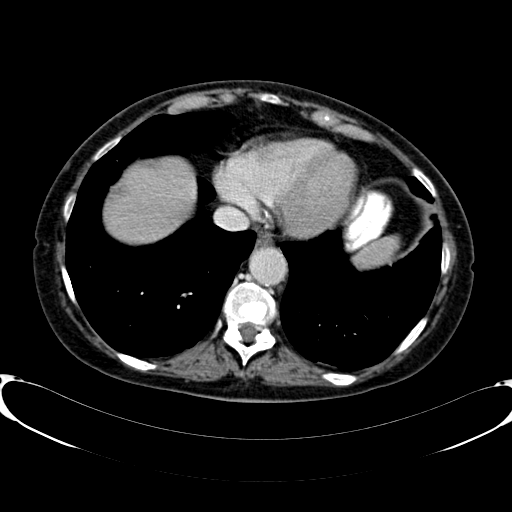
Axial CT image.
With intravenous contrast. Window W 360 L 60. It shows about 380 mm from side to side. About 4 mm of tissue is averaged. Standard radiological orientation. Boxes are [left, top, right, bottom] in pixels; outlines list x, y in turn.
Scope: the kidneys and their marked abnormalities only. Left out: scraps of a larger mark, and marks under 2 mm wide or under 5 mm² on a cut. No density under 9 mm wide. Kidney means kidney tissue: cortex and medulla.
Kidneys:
This slice is about 9 cm above the level of the kidney and shows no kidney.